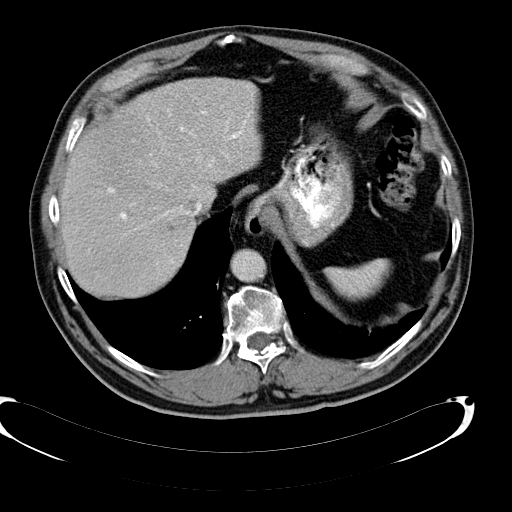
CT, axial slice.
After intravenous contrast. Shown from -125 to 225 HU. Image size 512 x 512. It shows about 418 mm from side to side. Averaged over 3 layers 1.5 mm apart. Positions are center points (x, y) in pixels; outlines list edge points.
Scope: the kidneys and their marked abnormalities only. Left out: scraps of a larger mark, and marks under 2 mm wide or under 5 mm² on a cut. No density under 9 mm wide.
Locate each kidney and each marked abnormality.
The slice lies above the level of the kidneys, by about 5 cm; no kidney tissue is cut.